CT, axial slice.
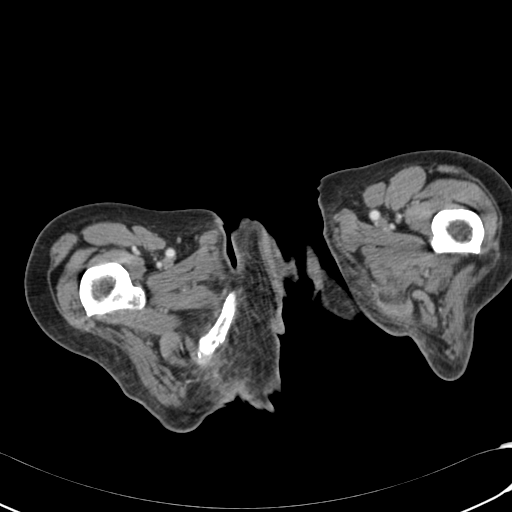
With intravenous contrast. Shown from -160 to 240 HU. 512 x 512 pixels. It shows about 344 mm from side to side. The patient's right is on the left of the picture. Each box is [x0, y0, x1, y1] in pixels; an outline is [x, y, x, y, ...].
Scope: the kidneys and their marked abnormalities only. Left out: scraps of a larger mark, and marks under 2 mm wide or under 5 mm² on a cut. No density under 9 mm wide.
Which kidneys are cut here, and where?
This slice is roughly 23 cm below the level of the kidneys and shows no kidney.
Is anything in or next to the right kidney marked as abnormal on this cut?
No.
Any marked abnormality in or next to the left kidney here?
No.